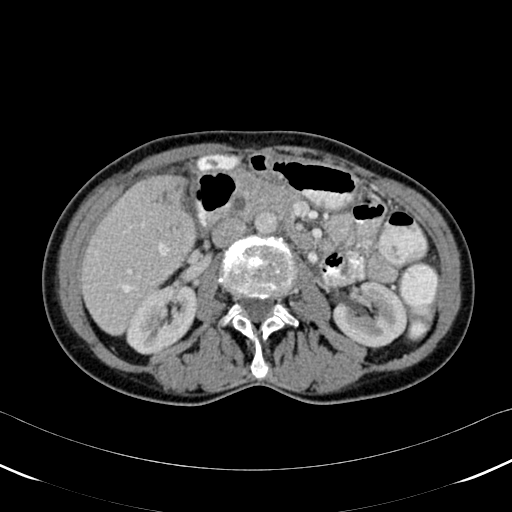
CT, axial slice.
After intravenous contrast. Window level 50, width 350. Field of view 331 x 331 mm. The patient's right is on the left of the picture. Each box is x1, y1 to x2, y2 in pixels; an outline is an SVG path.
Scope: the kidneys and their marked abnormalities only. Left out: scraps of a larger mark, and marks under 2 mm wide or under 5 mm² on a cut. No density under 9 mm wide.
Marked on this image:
Right kidney tissue: outline M173 283H181L182 285H186L188 288L193 289V293L195 294L196 305L195 317L193 318L189 329L184 334V336L181 337V339L177 340L175 343L168 346L167 348H163L162 350L156 351L155 353L141 354L134 348H131L127 342V329L128 325L130 324L131 316L135 313L136 308L141 304L142 300L145 298V295L149 294L155 289L166 288L167 286H171Z. Left kidney tissue: outline M367 282L383 285L395 294H397L402 302L406 313L407 325L404 330V333L384 346L366 347L354 342L339 329L334 320V308L338 303H345L350 307L355 314L360 317L370 316L375 311V309L370 302L362 294L360 286Z.
No focal lesion is recorded in either kidney on this cut.